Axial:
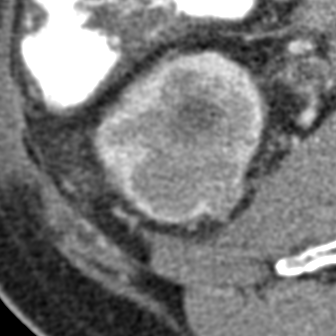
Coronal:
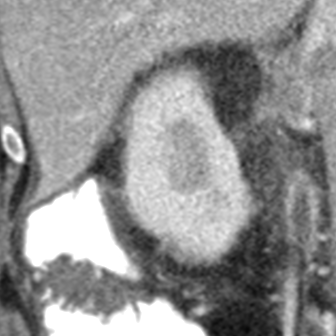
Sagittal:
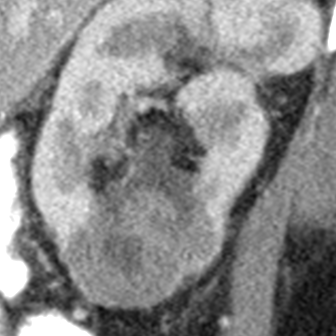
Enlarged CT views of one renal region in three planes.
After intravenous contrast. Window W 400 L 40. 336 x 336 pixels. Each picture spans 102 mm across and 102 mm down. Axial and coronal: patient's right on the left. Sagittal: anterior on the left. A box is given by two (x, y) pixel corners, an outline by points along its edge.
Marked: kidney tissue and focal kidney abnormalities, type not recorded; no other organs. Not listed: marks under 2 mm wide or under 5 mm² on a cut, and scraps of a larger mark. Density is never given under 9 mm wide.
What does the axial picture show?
Right kidney tissue: outline (203, 53) (227, 56) (237, 64) (244, 75) (257, 81) (263, 99) (261, 140) (258, 143) (255, 157) (243, 169) (237, 168) (230, 157) (244, 151) (250, 145) (251, 132) (249, 130) (250, 117) (248, 108) (252, 105) (231, 90) (216, 85) (205, 74) (197, 73) (194, 69) (185, 67) (173, 69) (163, 84) (163, 93) (156, 101) (155, 108) (143, 111) (135, 119) (117, 122) (106, 130) (109, 136) (117, 143) (126, 144) (133, 141) (142, 148) (144, 159) (135, 168) (132, 180) (139, 196) (155, 211) (164, 216) (163, 222) (157, 222) (127, 196) (114, 174) (102, 160) (100, 156) (101, 130) (104, 127) (106, 118) (112, 112) (115, 105) (145, 81) (166, 59) (177, 54); the slice crosses its lower third.
- 47 by 44 mm focal abnormality of the right kidney, outline (177, 67) (196, 69) (198, 73) (206, 74) (220, 87) (232, 90) (252, 105) (248, 110) (250, 116) (249, 129) (251, 131) (250, 146) (244, 152) (239, 152) (235, 156) (230, 157) (231, 160) (240, 169) (241, 177) (235, 179) (232, 183) (234, 186) (240, 188) (240, 195) (235, 205) (227, 214) (217, 215) (209, 205) (206, 204) (184, 217) (163, 217) (159, 215) (139, 197) (132, 181) (135, 167) (144, 158) (142, 149) (132, 141) (127, 144) (118, 144) (109, 137) (107, 129) (114, 123) (134, 119) (142, 111) (152, 109) (156, 105) (156, 100) (163, 92) (165, 79) (170, 71); average density 60 HU, lower than the kidney tissue beside it (about 140 HU).
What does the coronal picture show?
The right renal parenchyma is at (122, 71)-(250, 262).
Focal abnormality of the right kidney, at (178, 253)-(195, 263); only its edge is cut here.
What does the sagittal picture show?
Right kidney tissue: outline (113, 0) (314, 0) (321, 11) (322, 34) (311, 61) (295, 73) (276, 76) (266, 82) (257, 83) (253, 86) (257, 101) (268, 121) (268, 136) (263, 154) (254, 172) (223, 221) (221, 242) (215, 239) (212, 223) (203, 212) (203, 206) (213, 193) (213, 189) (210, 186) (195, 186) (185, 197) (172, 197) (164, 193) (149, 190) (144, 193) (141, 203) (134, 207) (126, 204) (116, 213) (110, 207) (95, 207) (92, 210) (91, 224) (88, 227) (81, 228) (67, 241) (67, 250) (65, 252) (58, 249) (42, 211) (36, 206) (31, 197) (30, 172) (36, 152) (37, 139) (42, 132) (50, 109) (55, 101) (61, 76) (69, 67) (91, 19) (partly outside the picture).
Focal abnormality of the right kidney, 51 by 35 mm, outline (196, 185) (213, 187) (213, 194) (208, 203) (203, 207) (203, 209) (212, 221) (214, 235) (219, 249) (206, 266) (195, 269) (186, 275) (182, 279) (181, 284) (168, 298) (148, 308) (108, 308) (83, 296) (68, 270) (64, 254) (67, 248) (67, 240) (78, 229) (90, 224) (93, 207) (109, 206) (117, 212) (124, 204) (134, 206) (139, 203) (146, 190) (166, 193) (174, 197) (183, 197).